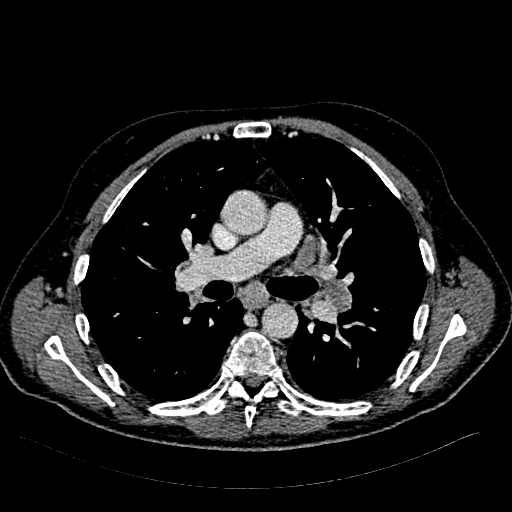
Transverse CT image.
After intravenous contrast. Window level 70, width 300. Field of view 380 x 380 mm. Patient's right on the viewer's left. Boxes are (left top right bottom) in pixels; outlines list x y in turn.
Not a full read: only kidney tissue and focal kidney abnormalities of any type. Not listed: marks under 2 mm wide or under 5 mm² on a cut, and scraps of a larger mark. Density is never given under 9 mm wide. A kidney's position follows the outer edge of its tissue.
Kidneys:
No kidney is on this slice, which lies about 16 cm above the level of the kidneys.